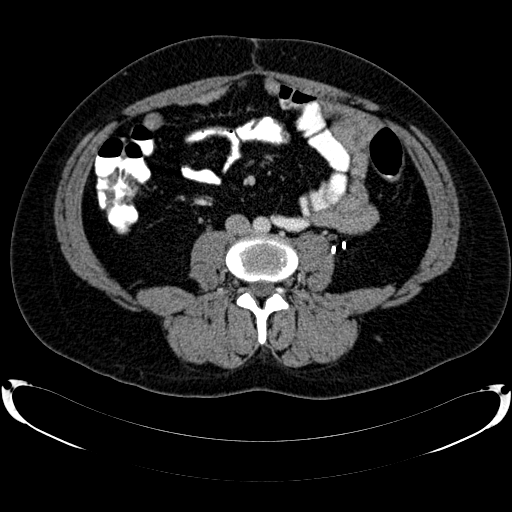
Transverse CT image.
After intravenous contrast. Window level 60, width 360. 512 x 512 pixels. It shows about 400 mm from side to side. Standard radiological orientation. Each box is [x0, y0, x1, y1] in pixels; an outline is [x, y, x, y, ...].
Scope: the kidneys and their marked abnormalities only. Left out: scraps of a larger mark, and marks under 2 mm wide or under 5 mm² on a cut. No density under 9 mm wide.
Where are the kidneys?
This slice is less than 3 cm below the level of the kidneys and shows no kidney.
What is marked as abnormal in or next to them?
None.